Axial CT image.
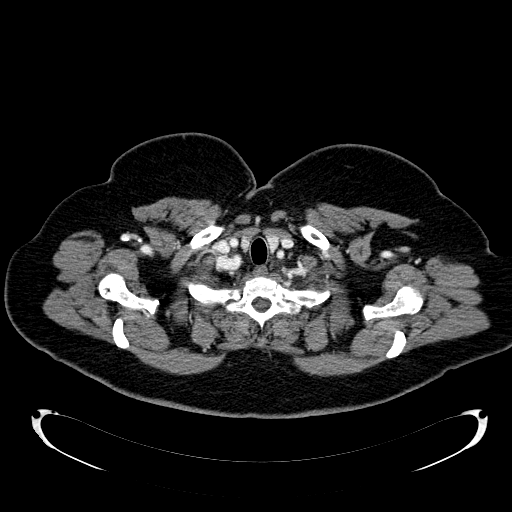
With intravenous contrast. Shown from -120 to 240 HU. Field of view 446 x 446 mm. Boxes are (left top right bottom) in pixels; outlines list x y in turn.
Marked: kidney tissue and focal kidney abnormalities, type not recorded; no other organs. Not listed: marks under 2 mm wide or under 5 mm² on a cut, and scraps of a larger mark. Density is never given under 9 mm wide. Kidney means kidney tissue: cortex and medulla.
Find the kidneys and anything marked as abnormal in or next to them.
This slice is about 26 cm above the level of the kidneys and shows no kidney.